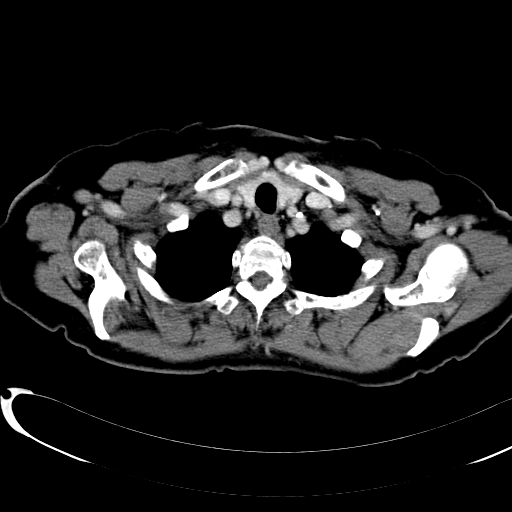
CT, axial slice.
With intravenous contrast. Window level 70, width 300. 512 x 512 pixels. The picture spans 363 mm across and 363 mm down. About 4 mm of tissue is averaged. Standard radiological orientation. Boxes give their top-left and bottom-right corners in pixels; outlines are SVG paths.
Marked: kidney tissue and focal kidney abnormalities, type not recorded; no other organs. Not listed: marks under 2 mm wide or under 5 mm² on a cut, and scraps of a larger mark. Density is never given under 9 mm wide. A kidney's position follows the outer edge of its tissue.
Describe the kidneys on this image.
The slice lies above the level of the kidneys, by about 24 cm; no kidney tissue is cut.